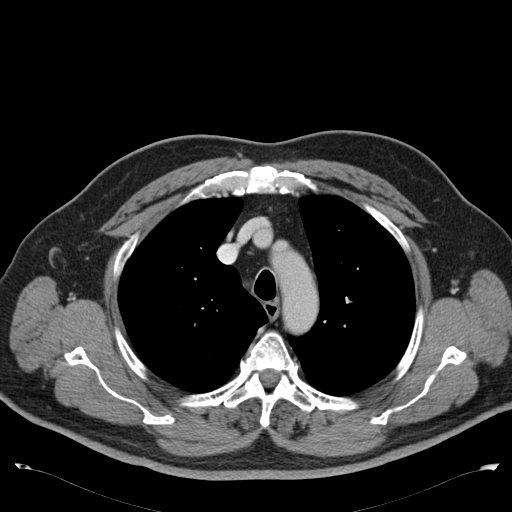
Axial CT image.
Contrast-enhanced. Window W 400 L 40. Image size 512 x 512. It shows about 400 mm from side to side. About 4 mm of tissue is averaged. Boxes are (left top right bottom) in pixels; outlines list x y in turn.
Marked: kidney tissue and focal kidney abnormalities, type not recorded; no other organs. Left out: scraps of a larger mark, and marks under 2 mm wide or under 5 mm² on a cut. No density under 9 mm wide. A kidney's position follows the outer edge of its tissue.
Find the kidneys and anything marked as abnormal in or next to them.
This slice is roughly 21 cm above the level of the kidneys and shows no kidney.